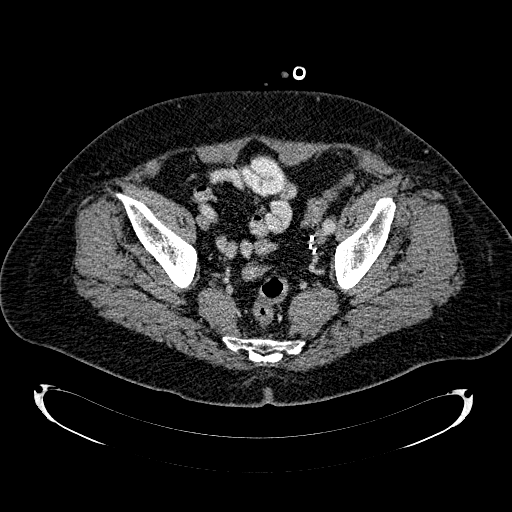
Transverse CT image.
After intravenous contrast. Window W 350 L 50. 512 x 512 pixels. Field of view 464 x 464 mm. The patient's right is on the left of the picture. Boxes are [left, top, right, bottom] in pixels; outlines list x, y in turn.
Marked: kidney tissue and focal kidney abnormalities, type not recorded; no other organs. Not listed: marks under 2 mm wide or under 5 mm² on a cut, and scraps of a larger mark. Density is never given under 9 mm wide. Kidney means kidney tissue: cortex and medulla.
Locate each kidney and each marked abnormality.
The slice lies below the level of the kidneys, by roughly 14 cm; no kidney tissue is cut.